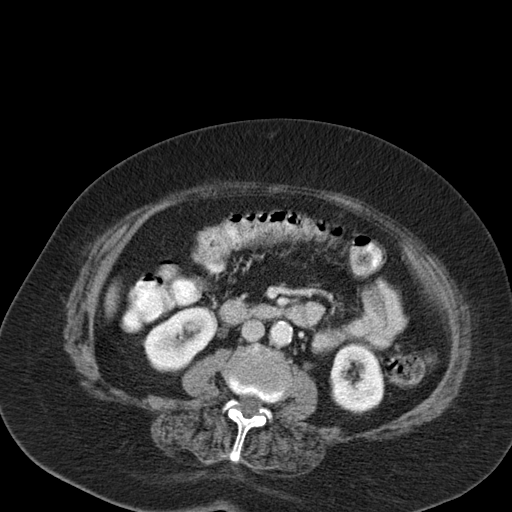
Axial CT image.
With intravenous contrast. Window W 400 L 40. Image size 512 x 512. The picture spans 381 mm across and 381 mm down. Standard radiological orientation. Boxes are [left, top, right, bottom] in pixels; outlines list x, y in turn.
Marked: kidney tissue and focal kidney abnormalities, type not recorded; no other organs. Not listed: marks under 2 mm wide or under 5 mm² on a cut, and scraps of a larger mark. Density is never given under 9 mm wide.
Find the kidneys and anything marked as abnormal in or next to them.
Right kidney [143, 306, 218, 372], cut through its lower pole. Left kidney [329, 343, 386, 413].
No focal abnormality is marked in either kidney on this image.